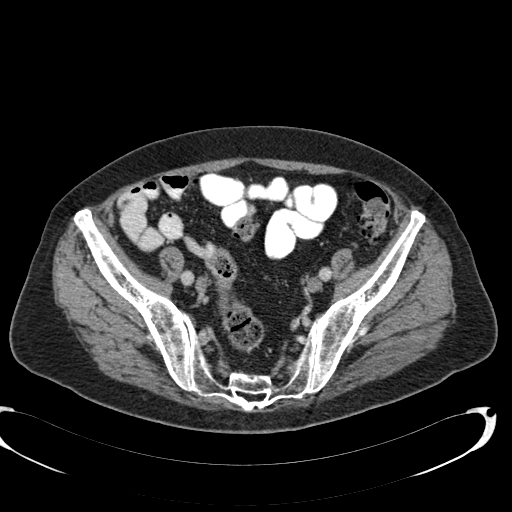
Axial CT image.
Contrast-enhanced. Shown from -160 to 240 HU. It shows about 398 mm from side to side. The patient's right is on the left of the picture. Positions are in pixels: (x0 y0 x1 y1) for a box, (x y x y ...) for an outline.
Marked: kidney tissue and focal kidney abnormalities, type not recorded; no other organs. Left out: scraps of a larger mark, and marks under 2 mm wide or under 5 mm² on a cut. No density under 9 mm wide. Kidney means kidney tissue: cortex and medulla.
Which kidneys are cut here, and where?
No kidney is on this slice, which lies about 12 cm below the level of the kidneys.
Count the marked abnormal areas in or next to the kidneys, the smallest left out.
None.